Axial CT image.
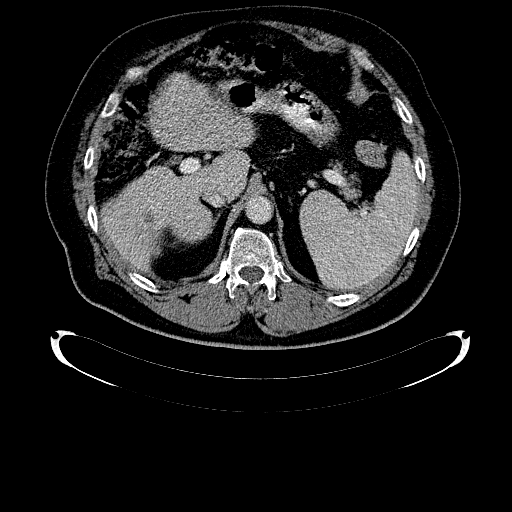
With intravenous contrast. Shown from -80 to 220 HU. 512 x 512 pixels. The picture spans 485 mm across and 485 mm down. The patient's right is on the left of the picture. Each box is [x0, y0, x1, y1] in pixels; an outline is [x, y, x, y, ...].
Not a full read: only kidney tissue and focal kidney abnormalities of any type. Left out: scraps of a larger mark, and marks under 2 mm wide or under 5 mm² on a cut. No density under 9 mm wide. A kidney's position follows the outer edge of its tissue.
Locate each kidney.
No kidney is on this slice, which lies less than 3 cm above the level of the kidneys.
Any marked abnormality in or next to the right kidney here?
No.
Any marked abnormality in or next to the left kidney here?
No.